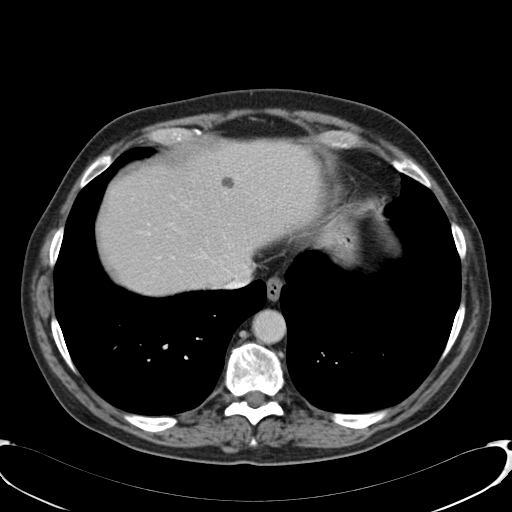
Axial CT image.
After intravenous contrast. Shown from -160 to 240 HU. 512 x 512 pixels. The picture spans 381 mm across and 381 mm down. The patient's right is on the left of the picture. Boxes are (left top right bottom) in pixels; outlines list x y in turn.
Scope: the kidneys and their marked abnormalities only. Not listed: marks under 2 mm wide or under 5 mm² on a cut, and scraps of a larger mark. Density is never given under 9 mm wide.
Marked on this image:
No kidney is on this slice, which lies roughly 7 cm above the level of the kidneys.